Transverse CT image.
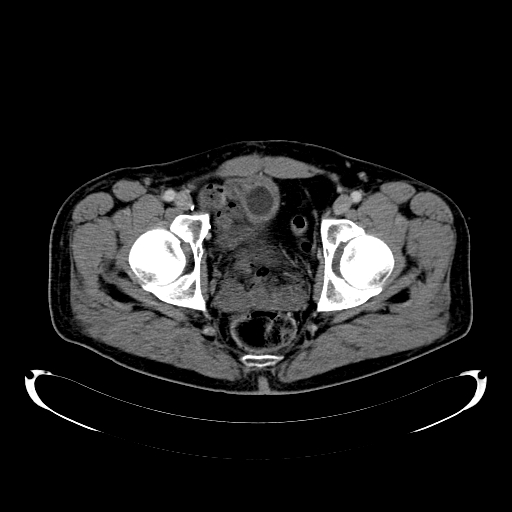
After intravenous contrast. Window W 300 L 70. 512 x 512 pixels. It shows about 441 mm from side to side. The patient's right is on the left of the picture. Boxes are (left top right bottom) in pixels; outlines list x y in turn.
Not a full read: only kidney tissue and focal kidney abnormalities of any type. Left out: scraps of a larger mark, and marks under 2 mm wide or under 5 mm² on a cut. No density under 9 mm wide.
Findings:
The slice lies below the level of the kidneys, by roughly 14 cm; no kidney tissue is cut.